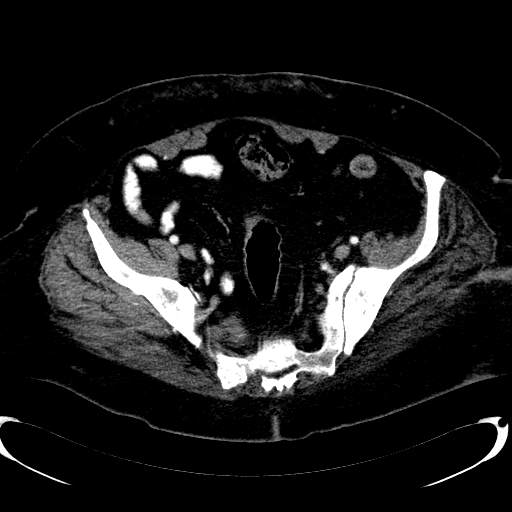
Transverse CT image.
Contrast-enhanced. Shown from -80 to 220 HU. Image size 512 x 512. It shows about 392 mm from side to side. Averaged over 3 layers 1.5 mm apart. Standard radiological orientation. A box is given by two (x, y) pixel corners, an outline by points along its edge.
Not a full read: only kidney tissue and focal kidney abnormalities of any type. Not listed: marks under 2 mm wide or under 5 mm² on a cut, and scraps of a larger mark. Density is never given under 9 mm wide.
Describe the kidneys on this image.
No kidney is on this slice, which lies about 12 cm below the level of the kidneys.